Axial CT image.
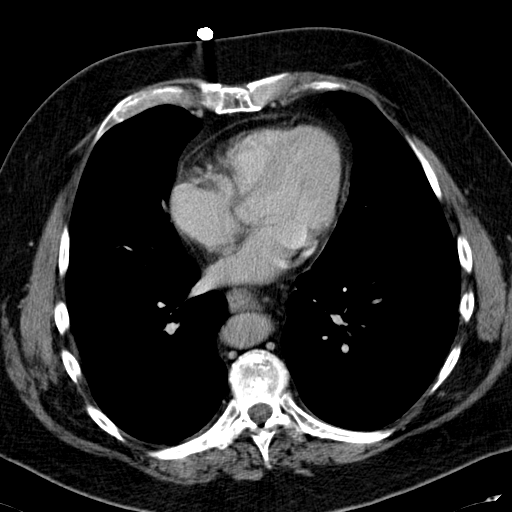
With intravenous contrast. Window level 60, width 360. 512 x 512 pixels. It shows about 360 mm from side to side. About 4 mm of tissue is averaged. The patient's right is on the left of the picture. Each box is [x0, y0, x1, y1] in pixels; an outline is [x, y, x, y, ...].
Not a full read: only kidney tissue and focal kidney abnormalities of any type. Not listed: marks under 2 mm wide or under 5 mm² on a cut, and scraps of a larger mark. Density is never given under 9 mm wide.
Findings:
No kidney is on this slice, which lies about 10 cm above the level of the kidneys.